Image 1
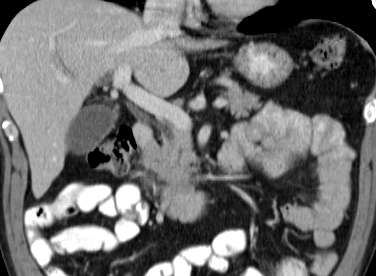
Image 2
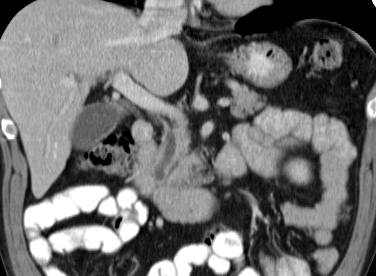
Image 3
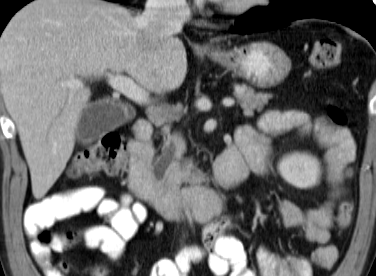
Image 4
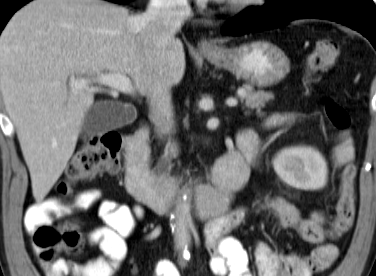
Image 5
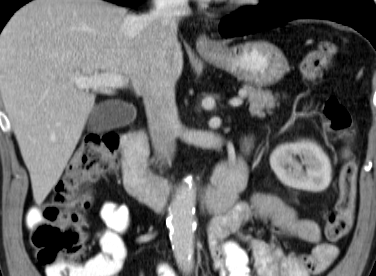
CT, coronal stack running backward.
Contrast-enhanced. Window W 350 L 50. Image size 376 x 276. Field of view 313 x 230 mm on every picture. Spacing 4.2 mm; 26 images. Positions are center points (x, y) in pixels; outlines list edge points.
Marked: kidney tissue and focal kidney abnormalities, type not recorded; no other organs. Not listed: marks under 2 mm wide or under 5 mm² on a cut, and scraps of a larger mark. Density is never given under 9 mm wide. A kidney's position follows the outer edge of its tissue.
The left kidney comes into view on image 2. Image 4: left kidney center (300, 167). No lesion is marked on images 1 to 5.
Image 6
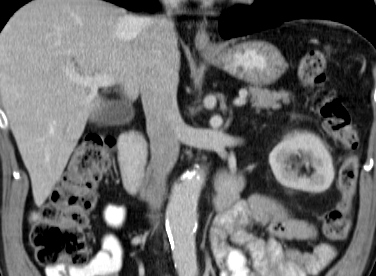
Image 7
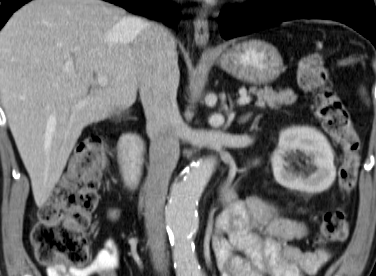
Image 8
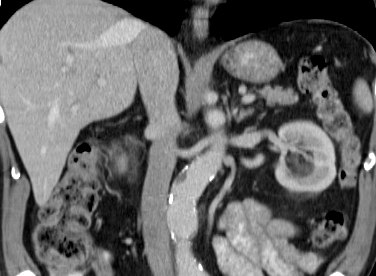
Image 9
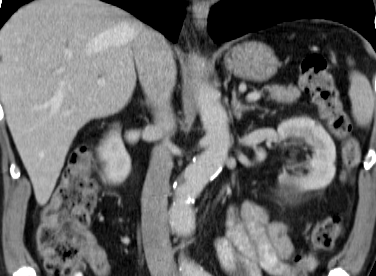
Right kidney: first seen on image 8. Image 6: left kidney center (301, 164). The left kidney has a lesion of 6 x 5 mm, seen on image 9, center (317, 123). Another lesion on the left continues beyond image 9.
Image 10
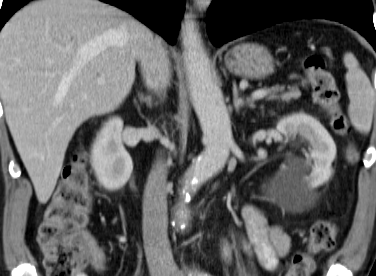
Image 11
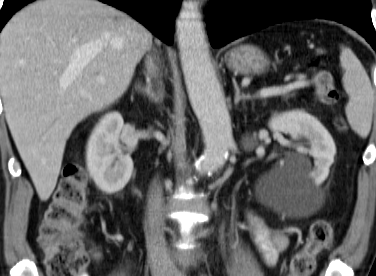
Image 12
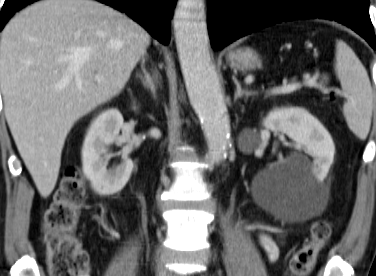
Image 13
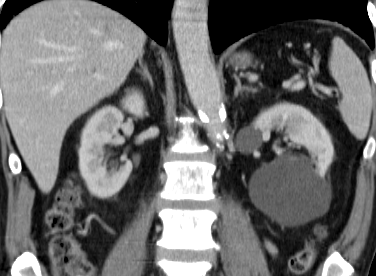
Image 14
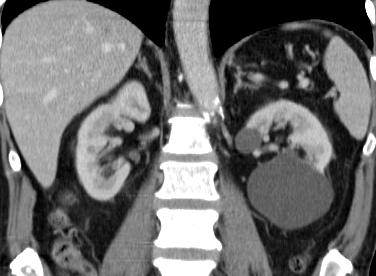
On image 13, right kidney center (111, 144) and left kidney outline (280, 102) (288, 102) (307, 108) (319, 119) (328, 132) (332, 142) (333, 155) (330, 165) (325, 174) (325, 178) (314, 171) (312, 166) (313, 166) (309, 162) (311, 159) (310, 155) (306, 148) (304, 146) (295, 144) (293, 138) (287, 133) (284, 128) (266, 128) (263, 131) (260, 131) (252, 127) (254, 121) (261, 112). The left kidney shows a lesion that goes on past image 14.
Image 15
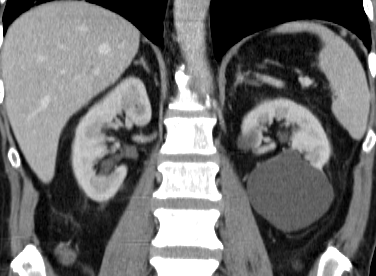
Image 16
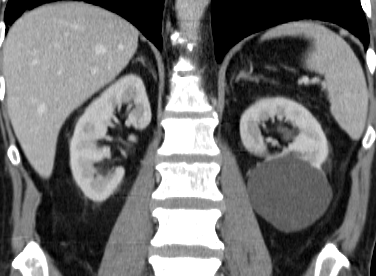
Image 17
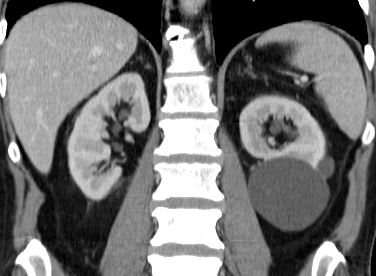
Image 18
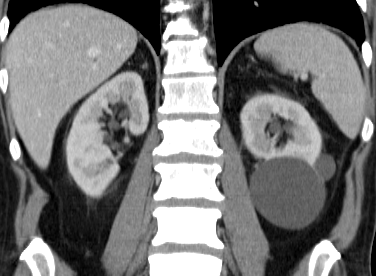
On image 16, right kidney center (111, 138) and left kidney outline (269, 98) (292, 99) (306, 108) (318, 120) (324, 132) (328, 154) (327, 158) (322, 163) (322, 169) (314, 168) (303, 159) (300, 159) (297, 156) (295, 156) (295, 152) (292, 152) (292, 155) (285, 157) (276, 157) (274, 159) (265, 160) (264, 157) (257, 156) (255, 153) (248, 150) (243, 144) (240, 135) (240, 119) (243, 113) (253, 102). Lesion of the left kidney, 25 x 23 mm, seen from image 11 to 15; on image 13 it is at center (248, 140); about 15 HU inside, close to water in density, darker than the nearby kidney tissue (about 115 HU). Another lesion on the left continues beyond image 18.
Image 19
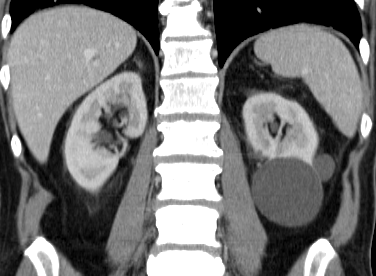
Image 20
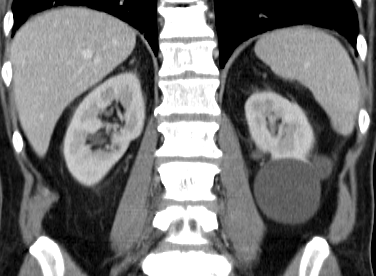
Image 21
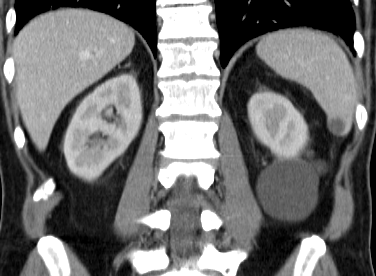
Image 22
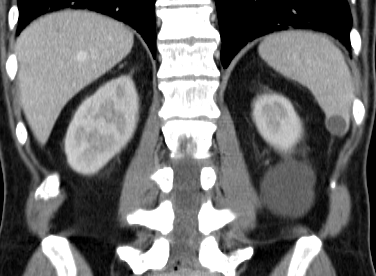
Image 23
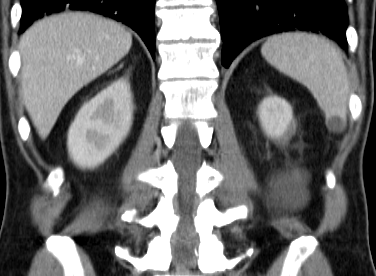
On image 23, right kidney center (101, 124) and left kidney center (275, 117). A lesion on the left continues beyond image 23.
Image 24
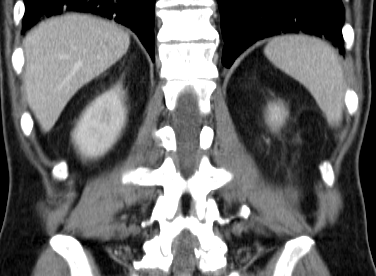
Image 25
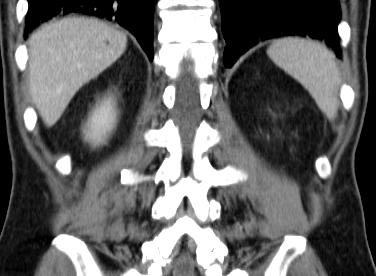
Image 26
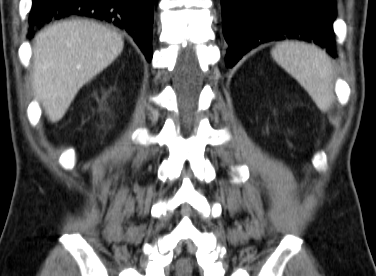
On image 24, right kidney center (100, 124) and left kidney center (276, 113). 74 x 69 mm lesion of the left kidney, seen from image 9 to 24; on image 15 it is at outline (285, 150) (297, 150) (302, 158) (307, 159) (313, 166) (319, 168) (332, 184) (334, 192) (332, 203) (328, 211) (321, 218) (305, 229) (289, 233) (280, 231) (260, 215) (251, 206) (247, 197) (247, 177) (251, 171) (259, 162) (264, 162) (267, 160) (271, 160) (275, 157) (278, 157); about 5 HU inside, close to water in density. Left kidney: last seen on image 24. The right kidney ends on image 25.
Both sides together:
Right kidney: about 11.5 cm long, about 180 mL of kidney tissue.
Left kidney: about 160 mL of kidney tissue, three marked lesions seen on these images.